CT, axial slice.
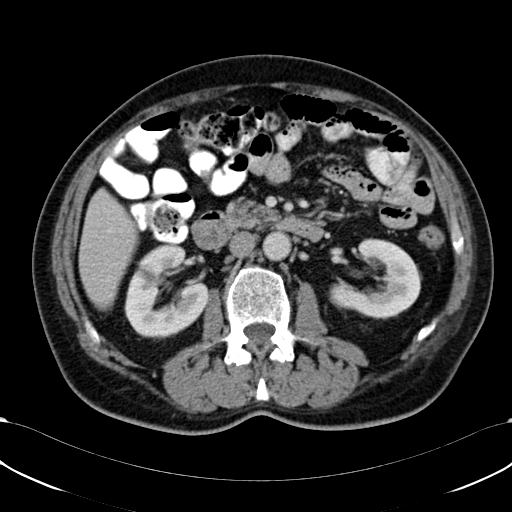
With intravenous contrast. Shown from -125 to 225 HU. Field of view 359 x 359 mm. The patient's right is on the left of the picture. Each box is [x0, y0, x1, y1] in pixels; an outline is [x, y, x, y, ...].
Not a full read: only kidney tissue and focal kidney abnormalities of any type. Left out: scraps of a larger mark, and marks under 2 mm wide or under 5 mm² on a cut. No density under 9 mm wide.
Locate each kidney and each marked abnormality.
Right kidney tissue: outline [164, 245, 168, 245, 169, 247, 183, 248, 184, 260, 177, 268, 169, 272, 168, 274, 164, 274, 161, 276, 161, 282, 157, 288, 158, 291, 157, 297, 155, 298, 154, 308, 159, 311, 160, 309, 169, 307, 171, 304, 174, 304, 180, 297, 181, 292, 188, 285, 191, 284, 205, 285, 208, 290, 208, 301, 201, 314, 188, 327, 176, 332, 173, 335, 169, 335, 168, 337, 147, 337, 146, 335, 140, 334, 139, 332, 135, 331, 135, 329, 131, 325, 130, 320, 127, 318, 126, 304, 128, 288, 130, 287, 131, 280, 133, 279, 135, 272, 138, 271, 143, 278, 148, 282, 155, 280, 156, 276, 152, 272, 144, 269, 140, 265, 140, 261, 143, 259, 145, 255, 149, 254, 151, 251, 156, 250, 158, 247, 163, 247]. Left kidney [329, 238, 423, 320], cut through its middle third.
1.5 x 0.8 cm focal abnormality of the right kidney, anterolateral part, at [136, 264, 157, 283].
No focal abnormality is marked in the left kidney on this image.